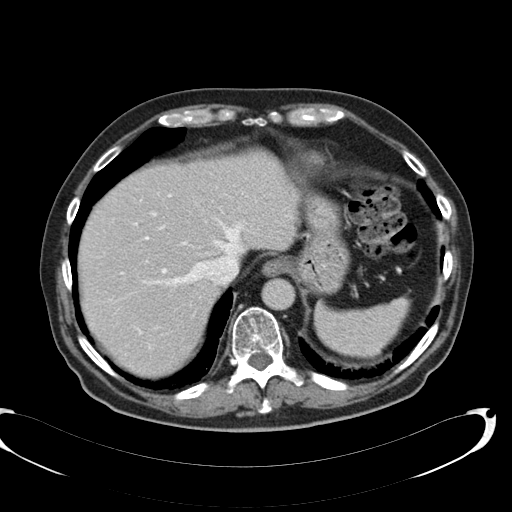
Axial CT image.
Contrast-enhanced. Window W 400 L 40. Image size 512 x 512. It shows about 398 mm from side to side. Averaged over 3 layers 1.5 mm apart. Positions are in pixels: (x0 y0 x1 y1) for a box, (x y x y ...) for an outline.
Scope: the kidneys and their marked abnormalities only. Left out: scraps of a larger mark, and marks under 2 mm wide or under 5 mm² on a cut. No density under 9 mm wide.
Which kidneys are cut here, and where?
The slice lies above the level of the kidneys, by roughly 5 cm; no kidney tissue is cut.
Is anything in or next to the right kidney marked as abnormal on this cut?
No.
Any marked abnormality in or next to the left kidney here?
No.